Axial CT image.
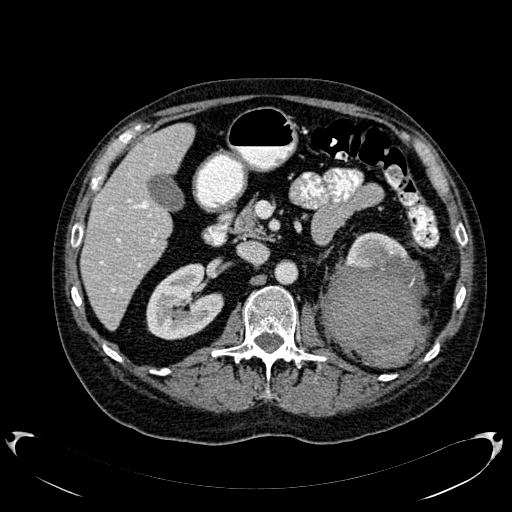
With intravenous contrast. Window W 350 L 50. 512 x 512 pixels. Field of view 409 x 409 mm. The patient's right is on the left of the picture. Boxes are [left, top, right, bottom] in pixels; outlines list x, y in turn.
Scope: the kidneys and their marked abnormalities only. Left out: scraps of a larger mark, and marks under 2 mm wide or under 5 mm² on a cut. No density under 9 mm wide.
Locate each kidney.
The right renal parenchyma is at [145, 262, 226, 341], cut through its interpolar region. Left kidney tissue: outline [368, 233, 378, 233, 386, 235, 387, 237, 401, 244, 409, 256, 391, 257, 387, 253, 381, 253, 375, 257, 372, 265, 370, 266, 362, 267, 355, 265, 345, 265, 352, 245, 359, 235].
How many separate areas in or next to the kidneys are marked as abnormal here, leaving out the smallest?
One.
- 9.4 x 8.7 cm abnormality of the left kidney, outline [380, 253, 388, 253, 392, 257, 409, 256, 416, 265, 421, 275, 423, 283, 426, 287, 426, 292, 422, 297, 421, 301, 421, 326, 423, 327, 424, 339, 410, 355, 406, 361, 406, 364, 404, 364, 403, 366, 391, 368, 372, 367, 372, 365, 365, 364, 366, 361, 351, 348, 342, 348, 344, 347, 338, 344, 340, 342, 328, 331, 324, 321, 322, 320, 322, 298, 323, 295, 325, 295, 327, 288, 338, 274, 336, 273, 336, 270, 338, 269, 337, 268, 340, 268, 344, 265, 356, 265, 363, 267, 369, 266, 372, 264, 375, 256]; attenuation near 55 HU, lower than the kidney tissue beside it (about 95 HU).
No abnormality is recorded in the right kidney on this cut.